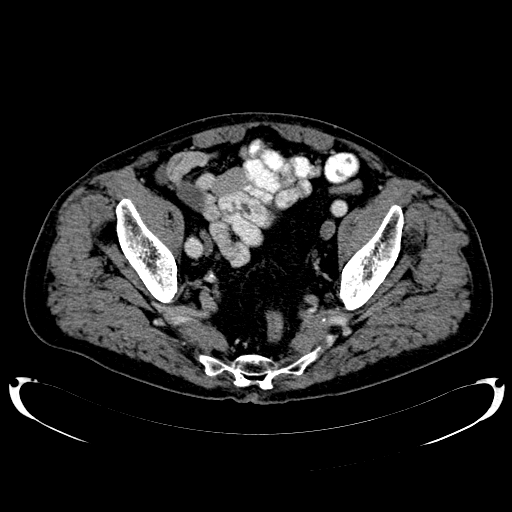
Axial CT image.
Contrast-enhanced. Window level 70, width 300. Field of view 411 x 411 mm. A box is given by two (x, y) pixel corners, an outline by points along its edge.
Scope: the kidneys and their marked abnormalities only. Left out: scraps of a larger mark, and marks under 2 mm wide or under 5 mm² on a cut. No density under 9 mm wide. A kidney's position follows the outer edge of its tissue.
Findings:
The slice lies below the level of the kidneys, by about 10 cm; no kidney tissue is cut.